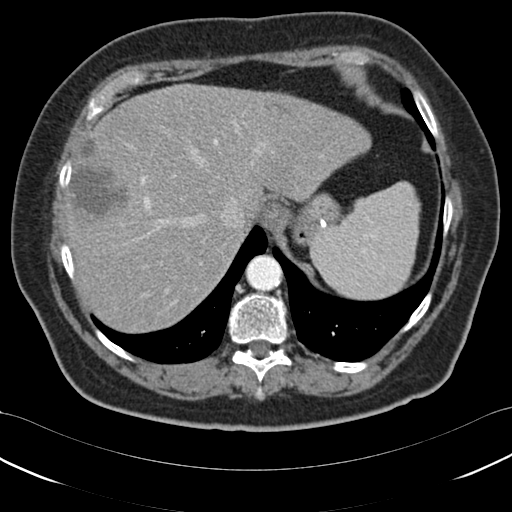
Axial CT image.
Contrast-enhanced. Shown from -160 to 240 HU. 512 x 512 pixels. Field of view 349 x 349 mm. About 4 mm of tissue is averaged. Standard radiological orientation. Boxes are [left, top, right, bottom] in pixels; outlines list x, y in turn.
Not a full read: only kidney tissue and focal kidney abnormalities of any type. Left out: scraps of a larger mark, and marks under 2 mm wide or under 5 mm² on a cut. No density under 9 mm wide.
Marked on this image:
This slice is less than 3 cm above the level of the kidneys and shows no kidney.